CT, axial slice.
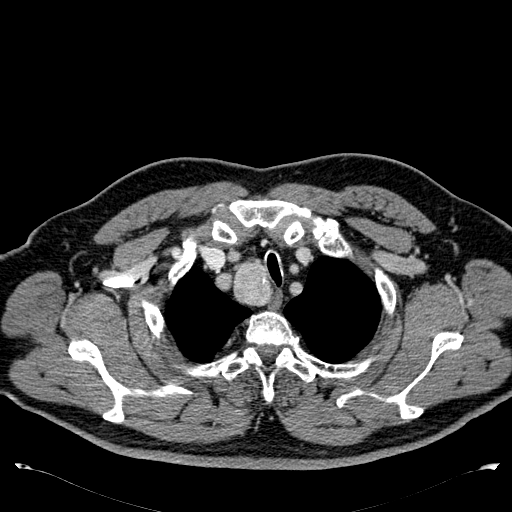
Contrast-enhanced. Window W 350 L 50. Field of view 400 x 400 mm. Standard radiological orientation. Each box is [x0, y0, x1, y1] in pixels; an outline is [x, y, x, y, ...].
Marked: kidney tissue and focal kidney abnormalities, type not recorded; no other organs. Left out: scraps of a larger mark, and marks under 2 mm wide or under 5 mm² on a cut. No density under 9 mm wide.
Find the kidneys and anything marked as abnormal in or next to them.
The slice lies above the level of the kidneys, by about 25 cm; no kidney tissue is cut.